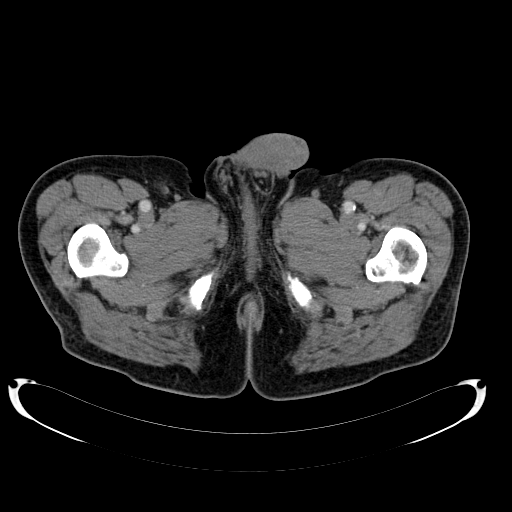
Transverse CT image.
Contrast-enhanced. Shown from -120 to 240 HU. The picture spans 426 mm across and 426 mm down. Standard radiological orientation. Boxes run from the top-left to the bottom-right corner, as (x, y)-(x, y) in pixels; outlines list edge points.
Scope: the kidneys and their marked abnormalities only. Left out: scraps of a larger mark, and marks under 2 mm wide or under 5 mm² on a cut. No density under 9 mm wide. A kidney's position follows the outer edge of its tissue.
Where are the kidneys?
No kidney is on this slice, which lies about 24 cm below the level of the kidneys.
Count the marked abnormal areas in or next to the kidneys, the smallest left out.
None.